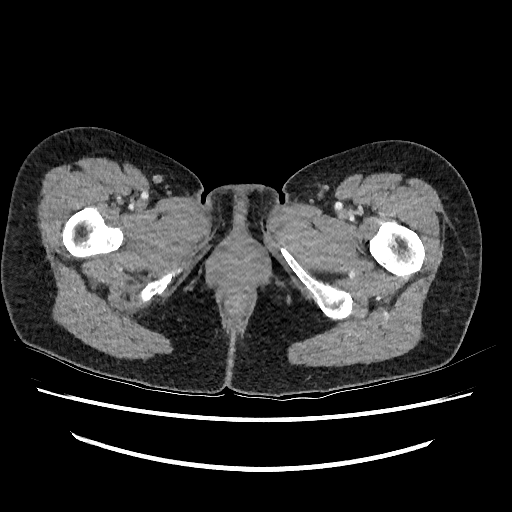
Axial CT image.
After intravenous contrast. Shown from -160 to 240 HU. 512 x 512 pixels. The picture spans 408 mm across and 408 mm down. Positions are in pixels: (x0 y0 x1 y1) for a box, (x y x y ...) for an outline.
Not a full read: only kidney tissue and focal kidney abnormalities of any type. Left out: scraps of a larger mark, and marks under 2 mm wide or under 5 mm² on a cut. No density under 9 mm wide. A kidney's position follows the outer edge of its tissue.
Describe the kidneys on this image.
No kidney is on this slice, which lies roughly 25 cm below the level of the kidneys.